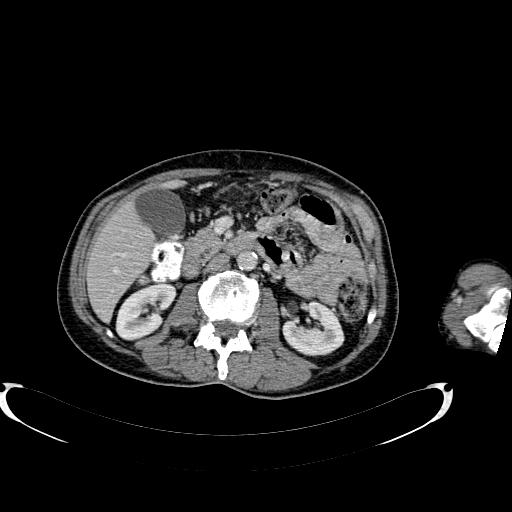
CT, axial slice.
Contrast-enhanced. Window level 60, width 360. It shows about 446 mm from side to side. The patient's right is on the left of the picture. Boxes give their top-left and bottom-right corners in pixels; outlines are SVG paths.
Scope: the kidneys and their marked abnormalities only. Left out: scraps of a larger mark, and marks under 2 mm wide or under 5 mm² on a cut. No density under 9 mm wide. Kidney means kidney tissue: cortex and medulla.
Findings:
Right kidney x1=114 y1=282 x2=178 y2=341. The left renal parenchyma is at x1=281 y1=300 x2=346 y2=357; the slice crosses its middle third.
No focal abnormality is marked in either kidney on this image.